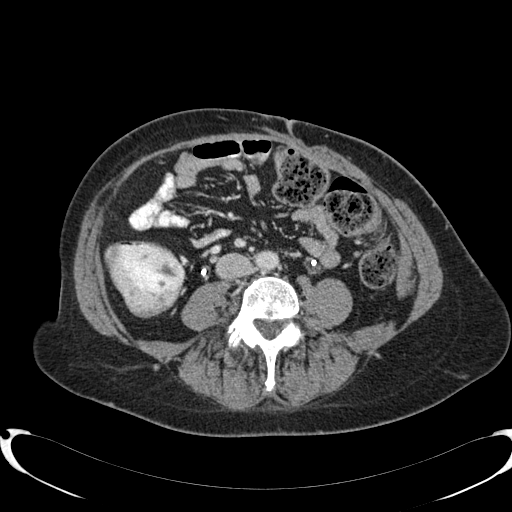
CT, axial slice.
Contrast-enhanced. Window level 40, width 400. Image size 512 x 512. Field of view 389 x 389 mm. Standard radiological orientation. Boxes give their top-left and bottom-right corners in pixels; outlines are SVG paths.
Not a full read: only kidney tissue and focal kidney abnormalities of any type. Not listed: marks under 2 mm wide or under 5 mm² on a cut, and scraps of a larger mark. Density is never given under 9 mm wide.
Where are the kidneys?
This slice is less than 3 cm below the level of the kidneys and shows no kidney.
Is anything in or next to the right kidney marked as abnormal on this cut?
No.
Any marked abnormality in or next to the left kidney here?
No.